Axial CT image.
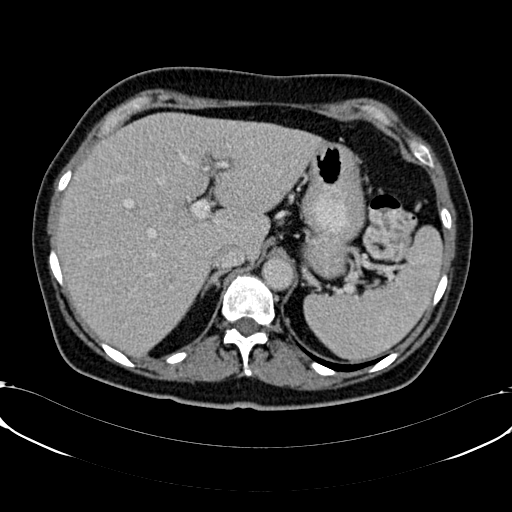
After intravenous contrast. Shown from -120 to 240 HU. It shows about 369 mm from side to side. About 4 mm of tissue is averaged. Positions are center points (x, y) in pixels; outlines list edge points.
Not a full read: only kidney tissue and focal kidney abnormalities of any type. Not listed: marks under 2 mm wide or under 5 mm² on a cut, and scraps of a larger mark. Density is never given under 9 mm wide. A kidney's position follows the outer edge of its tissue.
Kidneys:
The slice lies above the level of the kidneys, by less than 3 cm; no kidney tissue is cut.